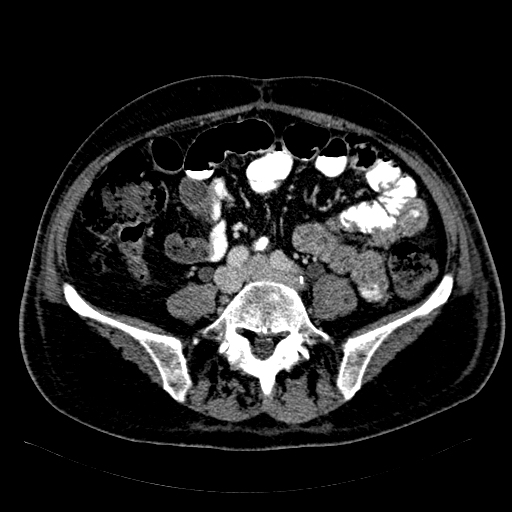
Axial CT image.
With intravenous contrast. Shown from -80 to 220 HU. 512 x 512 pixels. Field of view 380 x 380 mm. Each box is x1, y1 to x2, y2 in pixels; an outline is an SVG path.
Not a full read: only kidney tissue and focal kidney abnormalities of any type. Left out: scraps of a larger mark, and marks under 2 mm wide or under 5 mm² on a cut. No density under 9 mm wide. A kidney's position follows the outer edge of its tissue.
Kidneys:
This slice is less than 3 cm below the level of the kidneys and shows no kidney.